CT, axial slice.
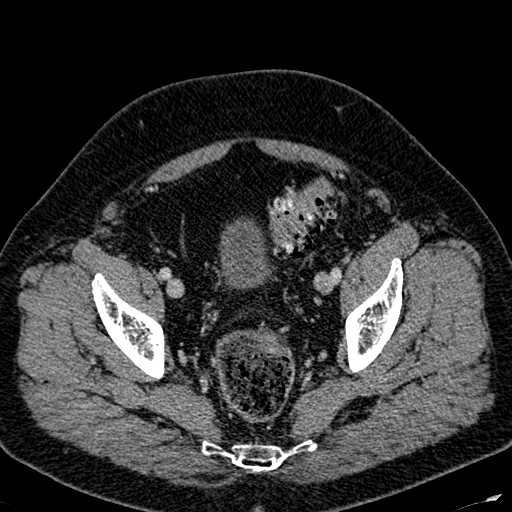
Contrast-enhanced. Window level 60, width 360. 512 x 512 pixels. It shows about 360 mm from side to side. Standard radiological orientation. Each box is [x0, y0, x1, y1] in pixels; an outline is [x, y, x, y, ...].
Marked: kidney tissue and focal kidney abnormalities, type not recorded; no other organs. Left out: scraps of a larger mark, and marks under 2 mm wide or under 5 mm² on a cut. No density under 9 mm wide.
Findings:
This slice is about 14 cm below the level of the kidneys and shows no kidney.